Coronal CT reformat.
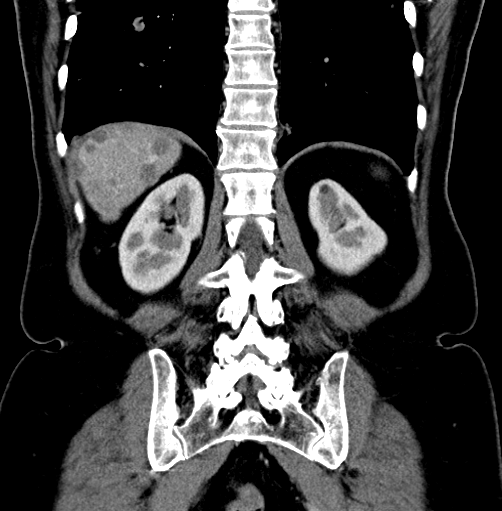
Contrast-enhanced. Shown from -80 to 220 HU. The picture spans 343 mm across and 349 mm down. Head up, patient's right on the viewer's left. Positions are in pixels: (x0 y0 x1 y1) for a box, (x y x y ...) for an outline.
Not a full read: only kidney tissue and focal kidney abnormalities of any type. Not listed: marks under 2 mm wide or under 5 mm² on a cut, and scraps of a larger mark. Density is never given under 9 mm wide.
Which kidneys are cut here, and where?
The right renal parenchyma is at (116 171 207 296). Left kidney (306 176 389 272).
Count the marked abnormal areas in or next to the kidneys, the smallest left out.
None.
No focal abnormality is marked in either kidney on this image.